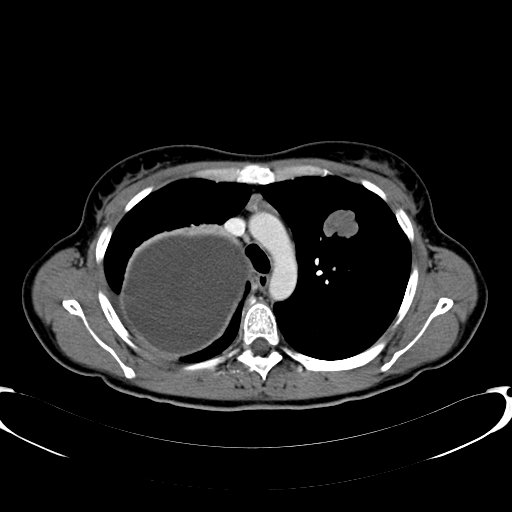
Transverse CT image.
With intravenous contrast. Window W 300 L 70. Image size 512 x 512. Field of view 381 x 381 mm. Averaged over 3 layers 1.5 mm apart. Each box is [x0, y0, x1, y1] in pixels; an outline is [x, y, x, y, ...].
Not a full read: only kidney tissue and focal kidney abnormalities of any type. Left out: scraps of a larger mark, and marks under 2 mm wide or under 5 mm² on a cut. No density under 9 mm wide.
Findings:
This slice is roughly 17 cm above the level of the kidneys and shows no kidney.